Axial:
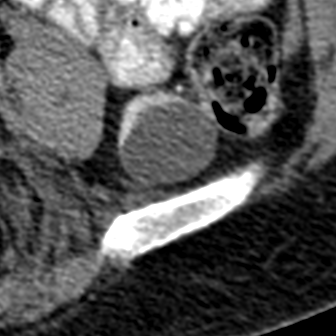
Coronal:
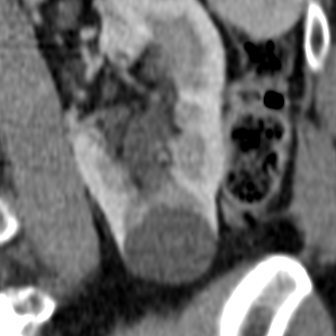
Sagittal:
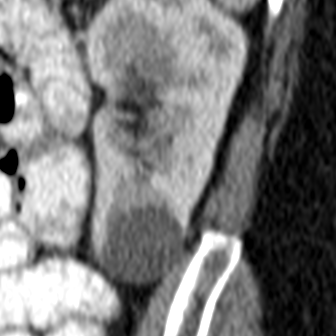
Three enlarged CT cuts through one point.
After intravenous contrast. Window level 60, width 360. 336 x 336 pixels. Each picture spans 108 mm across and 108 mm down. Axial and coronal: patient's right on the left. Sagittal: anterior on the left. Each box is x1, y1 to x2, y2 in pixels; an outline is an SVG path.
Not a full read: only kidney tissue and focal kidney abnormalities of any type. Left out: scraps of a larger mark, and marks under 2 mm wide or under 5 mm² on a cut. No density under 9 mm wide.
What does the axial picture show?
Left kidney tissue: outline M152 94H171L175 98V101L169 102L166 105H160L155 108L127 136L126 139H122L121 122L124 119V111L126 109L129 100L133 97H148Z, at the level of its lower pole.
The left kidney has an abnormality of 33 x 26 mm, at x1=119 y1=98 x2=220 y2=187; mean about 15 HU, close to water in density.
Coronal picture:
Left kidney tissue: outline M102 0H199L212 22L218 28L226 58L225 89L222 99V121L223 138L229 160L223 183L218 192L217 231H213L207 220L192 208H157L124 234L125 244L123 248L115 243L103 212L96 205L89 193L88 186L79 170L74 143V134L79 126L92 125L101 130L105 144L115 156L129 164L134 181L138 184L141 182L144 175L160 162L162 157L168 154L167 145L174 131L172 120L174 93L172 85L164 71V66L157 58L153 47L150 45L148 46L131 62L112 61L99 47L98 38L102 32Z (partly outside the picture).
Abnormality of the left kidney, lower pole, 30 x 26 mm, at x1=121 y1=206 x2=219 y2=289.
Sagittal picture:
Left kidney tissue: outline M106 0H205L211 6L220 7L225 15L237 19L244 28V32L247 36L248 52L245 71L241 75L237 85L226 124L217 144L211 174L188 220V230L183 231L163 208H136L106 231L105 244L102 250L98 251L95 248L93 234V214L96 193L94 125L105 103L106 98L85 61L84 32Z.
Abnormality of the left kidney, lower pole, 28 x 25 mm, at x1=98 y1=206 x2=187 y2=289.
Axial x1=119 y1=98 x2=220 y2=187, coronal x1=121 y1=206 x2=219 y2=289 and sagittal x1=98 y1=206 x2=187 y2=289 show the same abnormality: left kidney, lower pole, 31 x 27 x 25 mm (transverse x AP x craniocaudal).